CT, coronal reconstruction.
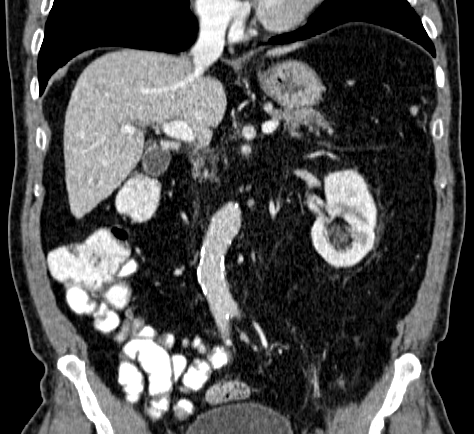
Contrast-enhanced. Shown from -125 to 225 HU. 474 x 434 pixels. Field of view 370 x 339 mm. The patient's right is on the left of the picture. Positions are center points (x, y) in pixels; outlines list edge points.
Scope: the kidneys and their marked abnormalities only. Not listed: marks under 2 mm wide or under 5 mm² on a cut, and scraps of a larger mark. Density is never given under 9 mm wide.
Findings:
The right kidney is not seen on this cut. Left kidney tissue: outline (337, 171) (356, 171) (361, 175) (363, 181) (366, 183) (367, 189) (371, 194) (377, 213) (374, 228) (374, 245) (371, 251) (366, 254) (360, 263) (357, 263) (352, 267) (343, 267) (341, 269) (337, 267) (332, 267) (326, 262) (316, 250) (311, 238) (311, 229) (317, 217) (325, 217) (327, 224) (325, 227) (329, 232) (329, 241) (332, 244) (334, 244) (337, 248) (344, 248) (352, 242) (350, 230) (344, 219) (342, 217) (337, 217) (336, 215) (328, 213) (328, 205) (325, 194) (325, 179) (328, 175) (331, 173) (335, 173).
No focal abnormality is marked in the left kidney on this image.